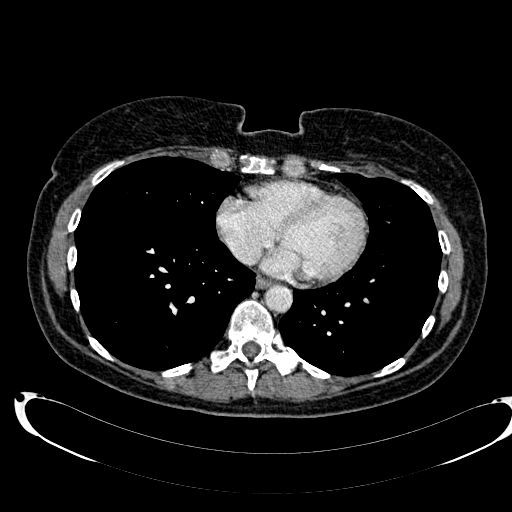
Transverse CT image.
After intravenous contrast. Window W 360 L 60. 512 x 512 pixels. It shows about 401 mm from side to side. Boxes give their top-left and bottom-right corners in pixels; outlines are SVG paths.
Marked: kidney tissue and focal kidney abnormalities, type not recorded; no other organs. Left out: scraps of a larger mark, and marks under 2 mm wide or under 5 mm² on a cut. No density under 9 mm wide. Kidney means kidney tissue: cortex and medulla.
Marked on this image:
This slice is roughly 9 cm above the level of the kidneys and shows no kidney.